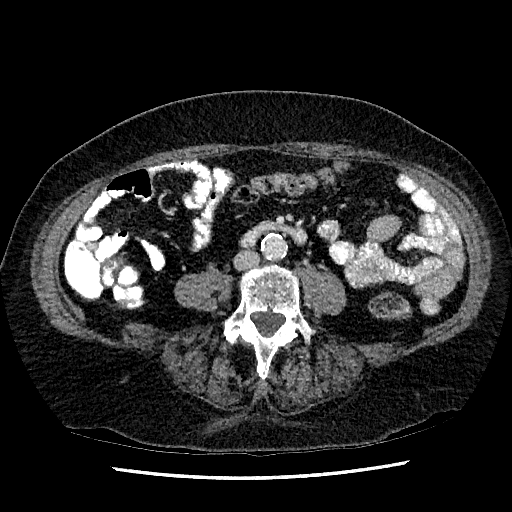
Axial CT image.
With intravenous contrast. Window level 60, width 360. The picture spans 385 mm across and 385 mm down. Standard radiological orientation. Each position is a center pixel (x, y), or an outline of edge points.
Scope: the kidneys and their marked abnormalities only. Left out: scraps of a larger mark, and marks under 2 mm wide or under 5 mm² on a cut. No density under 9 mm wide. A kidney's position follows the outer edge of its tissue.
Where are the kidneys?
The slice lies below the level of the kidneys, by less than 3 cm; no kidney tissue is cut.
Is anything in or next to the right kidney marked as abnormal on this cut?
No.
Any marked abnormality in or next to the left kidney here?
No.